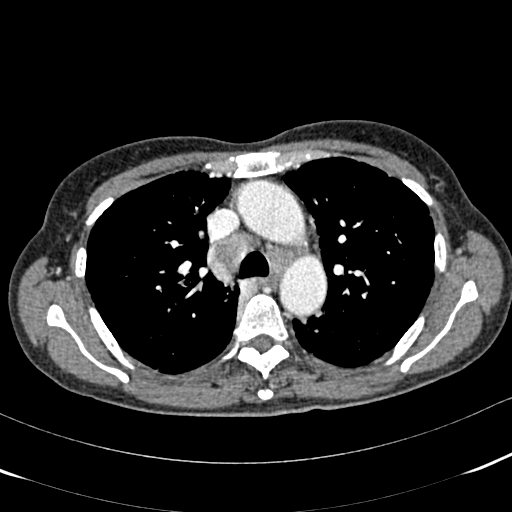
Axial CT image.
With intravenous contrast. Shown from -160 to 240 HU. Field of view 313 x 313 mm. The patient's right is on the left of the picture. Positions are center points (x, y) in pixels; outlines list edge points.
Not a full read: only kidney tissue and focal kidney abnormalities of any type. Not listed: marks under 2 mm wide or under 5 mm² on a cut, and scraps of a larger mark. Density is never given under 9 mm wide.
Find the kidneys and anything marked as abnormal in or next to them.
This slice is about 15 cm above the level of the kidneys and shows no kidney.